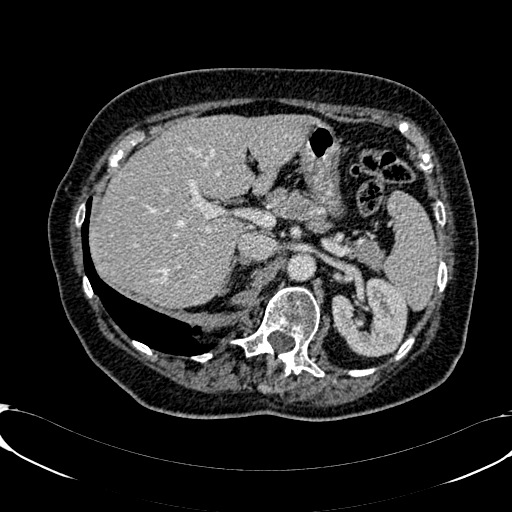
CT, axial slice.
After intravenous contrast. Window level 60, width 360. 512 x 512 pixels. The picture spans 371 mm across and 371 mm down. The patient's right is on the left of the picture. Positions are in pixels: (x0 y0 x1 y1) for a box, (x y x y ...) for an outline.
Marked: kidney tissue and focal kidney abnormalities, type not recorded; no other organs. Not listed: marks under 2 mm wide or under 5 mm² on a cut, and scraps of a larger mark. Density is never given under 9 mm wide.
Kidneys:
No right kidney on this image. Left kidney tissue: outline (378 278 393 284 404 295 407 307 407 320 403 340 397 350 383 356 357 355 352 351 335 325 333 320 332 301 336 295 344 295 348 298 353 304 353 319 357 329 362 334 370 333 373 330 374 313 366 294 366 283 371 279).
No focal abnormality is marked in the left kidney on this image.